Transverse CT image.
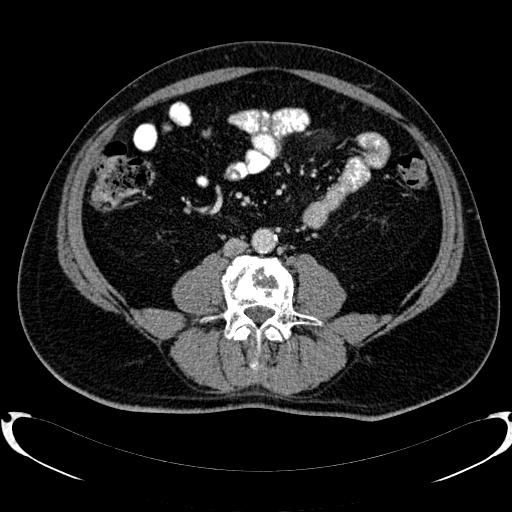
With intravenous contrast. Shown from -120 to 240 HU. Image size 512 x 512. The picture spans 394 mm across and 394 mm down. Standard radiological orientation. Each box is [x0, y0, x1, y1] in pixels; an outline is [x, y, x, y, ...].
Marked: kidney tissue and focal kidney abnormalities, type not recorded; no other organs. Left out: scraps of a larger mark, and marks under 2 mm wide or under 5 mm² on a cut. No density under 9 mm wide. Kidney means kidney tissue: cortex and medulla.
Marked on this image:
No kidney is on this slice, which lies less than 3 cm below the level of the kidneys.